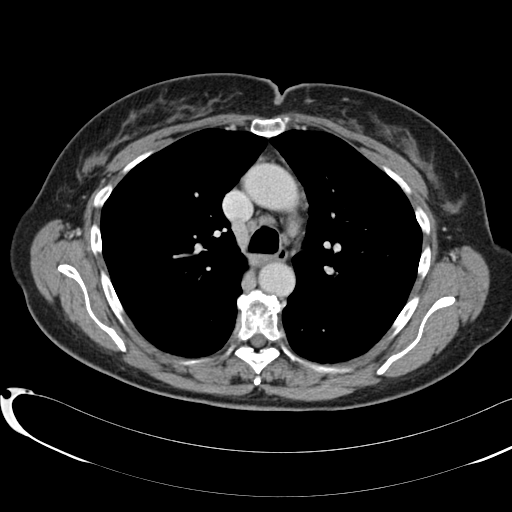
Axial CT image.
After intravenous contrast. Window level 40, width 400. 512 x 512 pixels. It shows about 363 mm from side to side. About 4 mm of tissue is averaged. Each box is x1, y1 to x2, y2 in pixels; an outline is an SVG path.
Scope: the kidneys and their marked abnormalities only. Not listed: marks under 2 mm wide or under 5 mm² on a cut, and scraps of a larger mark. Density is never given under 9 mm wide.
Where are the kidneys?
This slice is about 17 cm above the level of the kidneys and shows no kidney.
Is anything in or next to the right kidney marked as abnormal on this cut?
No.
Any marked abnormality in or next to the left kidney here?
No.